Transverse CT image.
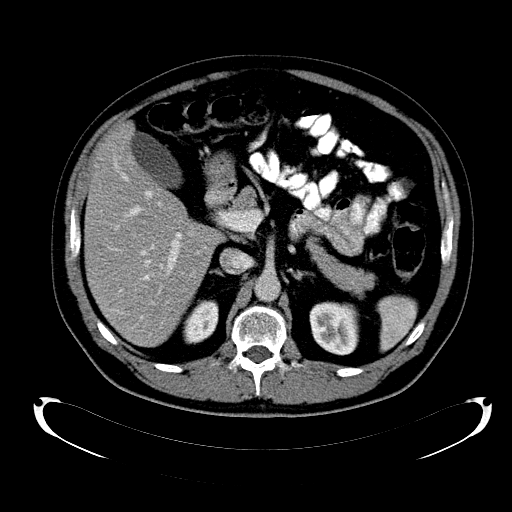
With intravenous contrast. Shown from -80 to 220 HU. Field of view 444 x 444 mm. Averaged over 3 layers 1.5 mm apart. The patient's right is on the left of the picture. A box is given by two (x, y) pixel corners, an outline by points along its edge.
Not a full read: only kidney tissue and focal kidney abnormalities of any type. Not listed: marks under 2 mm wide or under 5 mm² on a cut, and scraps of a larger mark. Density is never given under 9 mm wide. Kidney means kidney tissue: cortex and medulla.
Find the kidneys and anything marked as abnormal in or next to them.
Right kidney (182, 298)-(220, 346), at the level of its upper pole. Left kidney (308, 301)-(360, 357), at the level of its upper pole.
No focal lesion is recorded in either kidney on this cut.